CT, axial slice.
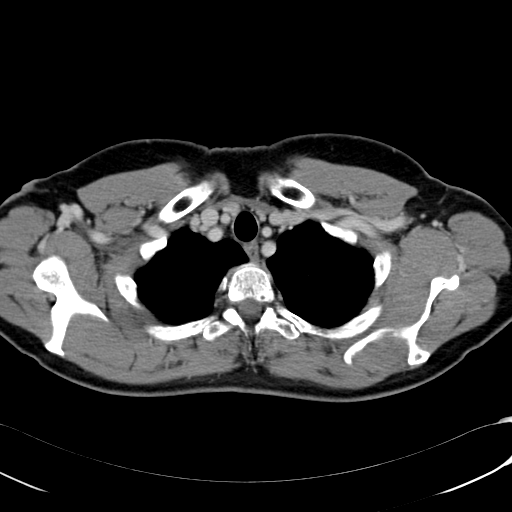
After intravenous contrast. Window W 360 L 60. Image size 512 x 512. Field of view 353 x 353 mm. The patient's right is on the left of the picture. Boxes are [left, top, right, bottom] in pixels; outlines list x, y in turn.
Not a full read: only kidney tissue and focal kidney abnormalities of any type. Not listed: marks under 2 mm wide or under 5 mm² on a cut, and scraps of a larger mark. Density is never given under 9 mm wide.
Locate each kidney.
No kidney is on this slice, which lies roughly 24 cm above the level of the kidneys.
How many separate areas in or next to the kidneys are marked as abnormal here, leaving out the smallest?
None.